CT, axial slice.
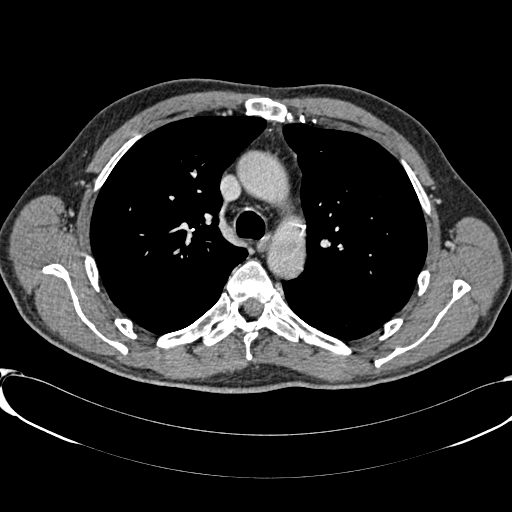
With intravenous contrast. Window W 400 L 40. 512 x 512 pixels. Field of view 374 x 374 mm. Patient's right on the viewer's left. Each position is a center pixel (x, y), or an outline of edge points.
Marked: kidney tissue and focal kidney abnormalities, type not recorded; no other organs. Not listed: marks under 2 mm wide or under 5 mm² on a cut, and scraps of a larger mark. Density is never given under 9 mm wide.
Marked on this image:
The slice lies above the level of the kidneys, by roughly 17 cm; no kidney tissue is cut.